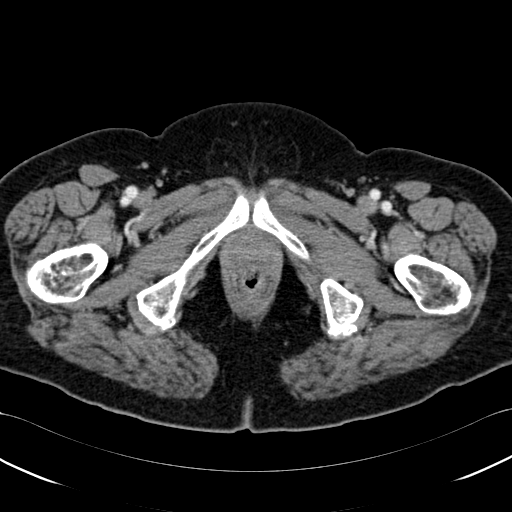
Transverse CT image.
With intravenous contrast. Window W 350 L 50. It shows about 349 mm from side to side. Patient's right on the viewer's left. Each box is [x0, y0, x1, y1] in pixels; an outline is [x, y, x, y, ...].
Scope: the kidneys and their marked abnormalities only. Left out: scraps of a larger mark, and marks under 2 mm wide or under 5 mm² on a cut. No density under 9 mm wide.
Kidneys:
This slice is roughly 20 cm below the level of the kidneys and shows no kidney.